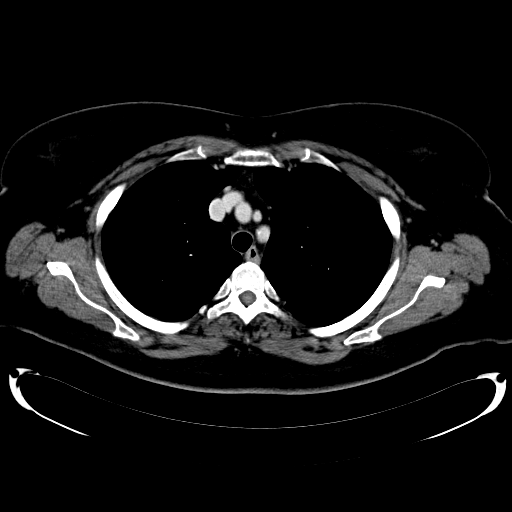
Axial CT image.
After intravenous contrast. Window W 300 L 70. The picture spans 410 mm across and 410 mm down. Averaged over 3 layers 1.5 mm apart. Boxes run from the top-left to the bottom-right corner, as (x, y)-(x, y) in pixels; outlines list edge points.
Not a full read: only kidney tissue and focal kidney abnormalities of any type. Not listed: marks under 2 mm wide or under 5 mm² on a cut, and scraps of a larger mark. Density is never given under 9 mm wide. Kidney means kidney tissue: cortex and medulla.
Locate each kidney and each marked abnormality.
This slice is about 27 cm above the level of the kidney and shows no kidney.